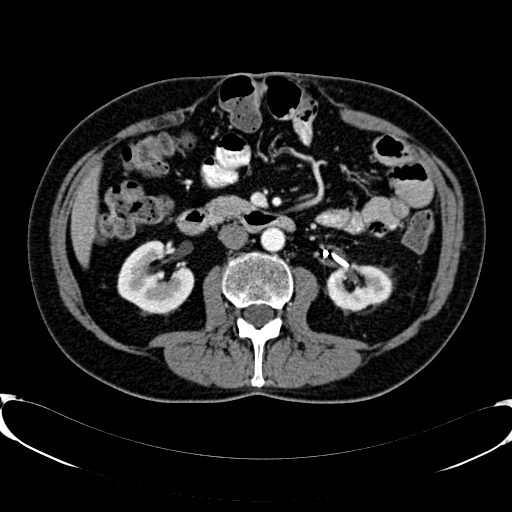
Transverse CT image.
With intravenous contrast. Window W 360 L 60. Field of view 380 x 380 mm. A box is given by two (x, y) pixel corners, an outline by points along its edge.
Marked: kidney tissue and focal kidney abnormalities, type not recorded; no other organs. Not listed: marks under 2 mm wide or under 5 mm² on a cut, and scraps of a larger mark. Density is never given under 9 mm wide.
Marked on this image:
The right renal parenchyma is at (116, 239)-(196, 316), at the level of its mid portion. The left renal parenchyma is at (325, 263)-(394, 313).
No abnormality is recorded in either kidney on this cut.